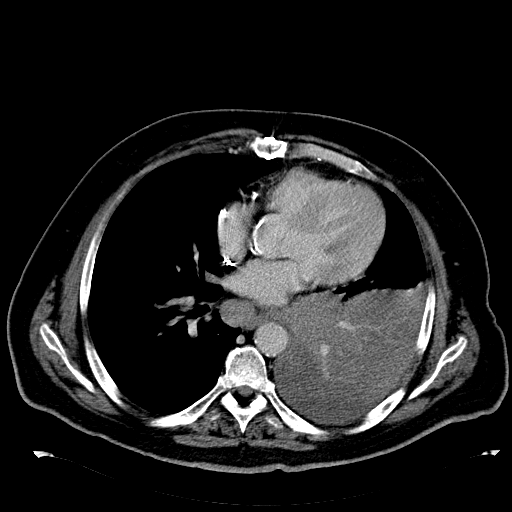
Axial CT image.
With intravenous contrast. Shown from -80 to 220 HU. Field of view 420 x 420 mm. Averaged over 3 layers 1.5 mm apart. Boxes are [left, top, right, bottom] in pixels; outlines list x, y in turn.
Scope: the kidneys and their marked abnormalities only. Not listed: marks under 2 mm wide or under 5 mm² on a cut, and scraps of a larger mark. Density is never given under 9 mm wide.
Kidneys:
This slice is roughly 14 cm above the level of the kidneys and shows no kidney.